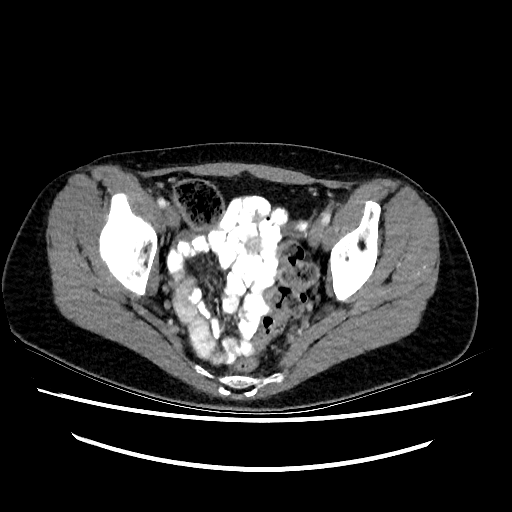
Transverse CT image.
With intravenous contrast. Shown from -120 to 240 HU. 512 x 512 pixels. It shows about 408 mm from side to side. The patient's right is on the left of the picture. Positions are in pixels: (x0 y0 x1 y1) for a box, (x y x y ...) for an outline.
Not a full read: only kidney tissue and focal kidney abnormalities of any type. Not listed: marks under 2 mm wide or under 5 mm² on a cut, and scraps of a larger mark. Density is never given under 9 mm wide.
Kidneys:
This slice is about 15 cm below the level of the kidneys and shows no kidney.